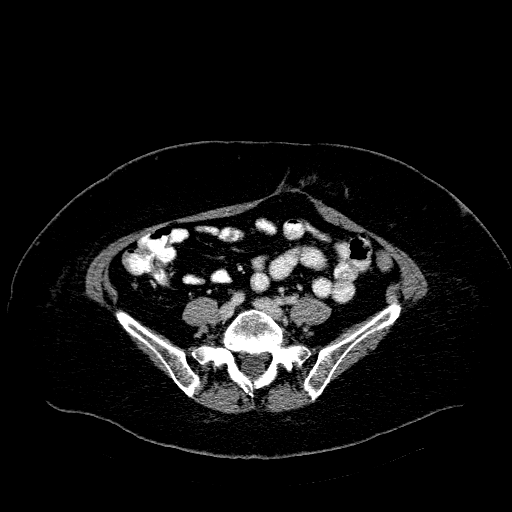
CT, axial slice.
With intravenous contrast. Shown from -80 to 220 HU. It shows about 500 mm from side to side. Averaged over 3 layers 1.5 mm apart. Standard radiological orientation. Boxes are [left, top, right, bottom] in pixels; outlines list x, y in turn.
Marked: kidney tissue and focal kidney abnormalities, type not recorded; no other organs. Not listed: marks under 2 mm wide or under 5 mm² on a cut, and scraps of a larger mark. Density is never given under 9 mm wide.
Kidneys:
No kidney is on this slice, which lies roughly 7 cm below the level of the kidneys.